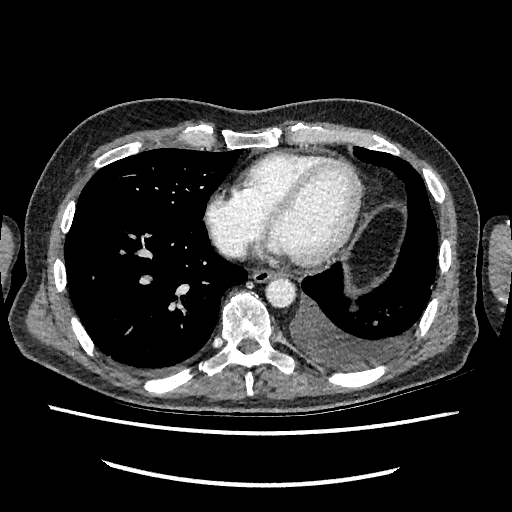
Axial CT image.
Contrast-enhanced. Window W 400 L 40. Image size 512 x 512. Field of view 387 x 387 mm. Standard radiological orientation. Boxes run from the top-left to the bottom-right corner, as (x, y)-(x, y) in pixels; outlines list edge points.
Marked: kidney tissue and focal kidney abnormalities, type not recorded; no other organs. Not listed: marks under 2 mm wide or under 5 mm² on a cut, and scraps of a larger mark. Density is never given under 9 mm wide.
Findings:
No kidney is on this slice, which lies roughly 9 cm above the level of the kidney.